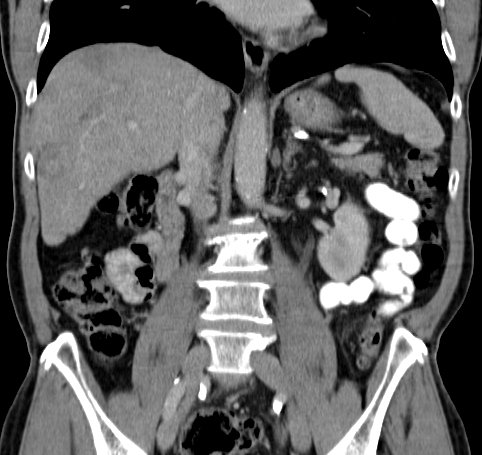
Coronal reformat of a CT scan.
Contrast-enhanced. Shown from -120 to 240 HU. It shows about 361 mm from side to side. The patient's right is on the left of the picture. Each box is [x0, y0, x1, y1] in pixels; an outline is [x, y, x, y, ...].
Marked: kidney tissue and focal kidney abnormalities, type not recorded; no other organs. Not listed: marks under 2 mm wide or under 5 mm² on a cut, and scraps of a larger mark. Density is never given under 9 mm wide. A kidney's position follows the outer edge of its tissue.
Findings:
The right kidney is not seen on this cut. Left kidney tissue: outline [344, 202, 353, 203, 363, 212, 366, 226, 368, 228, 368, 244, 365, 249, 361, 272, 348, 282, 340, 283, 324, 271, 318, 260, 318, 243, 320, 237, 327, 236, 330, 231, 334, 228, 335, 223, 333, 221, 333, 214].
The left kidney shows no marked lesion here.